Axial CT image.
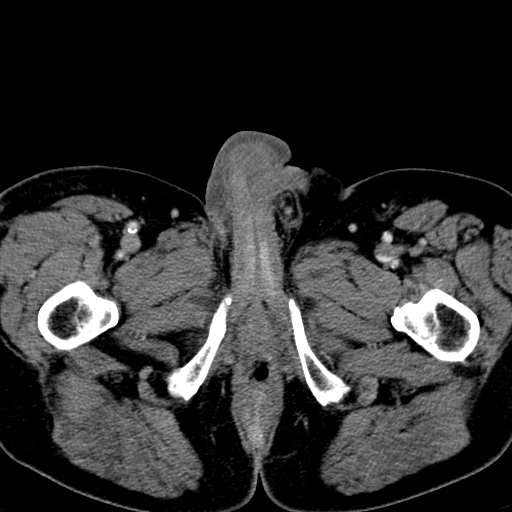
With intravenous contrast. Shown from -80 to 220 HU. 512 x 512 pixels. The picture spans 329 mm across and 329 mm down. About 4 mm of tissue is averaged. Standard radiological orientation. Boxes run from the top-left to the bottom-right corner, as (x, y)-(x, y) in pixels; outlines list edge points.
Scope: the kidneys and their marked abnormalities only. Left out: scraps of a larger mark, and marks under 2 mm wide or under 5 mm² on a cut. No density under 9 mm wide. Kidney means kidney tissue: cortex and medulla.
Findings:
No kidney is on this slice, which lies about 21 cm below the level of the kidneys.